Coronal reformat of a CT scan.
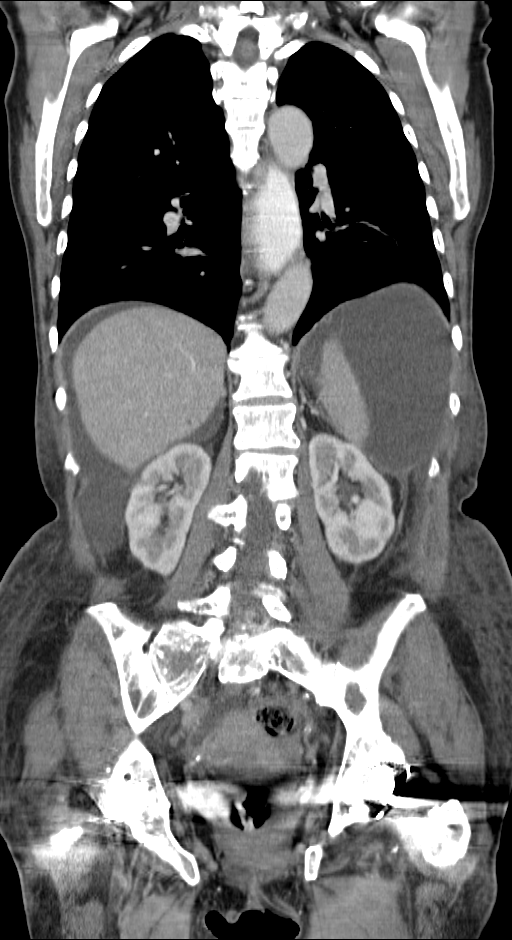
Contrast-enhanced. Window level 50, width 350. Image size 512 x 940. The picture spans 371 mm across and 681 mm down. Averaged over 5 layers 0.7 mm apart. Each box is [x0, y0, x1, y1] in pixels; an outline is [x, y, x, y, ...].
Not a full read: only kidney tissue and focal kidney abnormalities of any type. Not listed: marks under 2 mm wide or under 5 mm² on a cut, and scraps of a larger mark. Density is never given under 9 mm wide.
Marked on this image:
Right kidney [124, 441, 213, 579]. Left kidney [307, 433, 397, 564].
No focal lesion is recorded in either kidney on this cut.